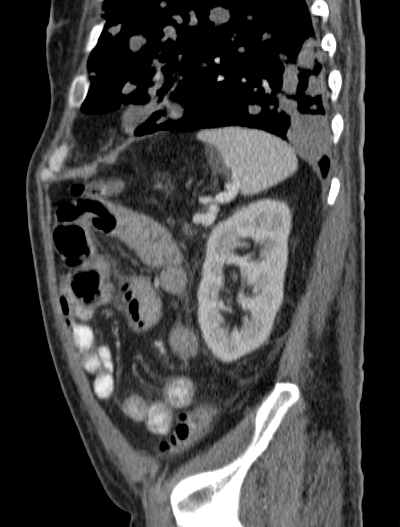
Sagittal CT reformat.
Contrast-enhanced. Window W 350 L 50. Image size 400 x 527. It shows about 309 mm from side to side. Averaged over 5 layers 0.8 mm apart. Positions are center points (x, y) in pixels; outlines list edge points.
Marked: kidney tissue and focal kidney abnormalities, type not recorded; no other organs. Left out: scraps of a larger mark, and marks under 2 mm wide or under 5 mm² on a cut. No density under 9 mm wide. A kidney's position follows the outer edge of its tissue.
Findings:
Left kidney tissue: outline (264, 199) (284, 201) (288, 205) (292, 216) (292, 225) (288, 240) (288, 264) (287, 271) (285, 274) (283, 301) (276, 315) (270, 336) (266, 342) (253, 352) (245, 356) (242, 356) (240, 359) (232, 363) (223, 363) (213, 354) (209, 347) (207, 346) (200, 325) (198, 323) (198, 289) (200, 287) (202, 278) (202, 268) (205, 260) (207, 241) (211, 232) (218, 224) (228, 219) (241, 208) (255, 201).
The left kidney shows no marked focal abnormality here.